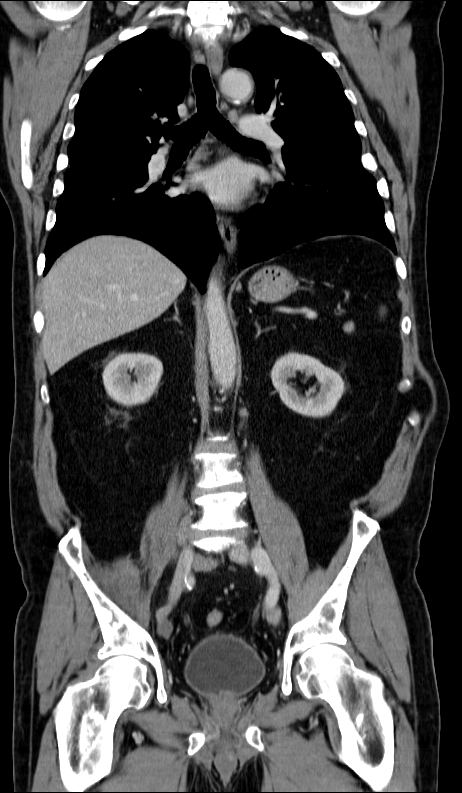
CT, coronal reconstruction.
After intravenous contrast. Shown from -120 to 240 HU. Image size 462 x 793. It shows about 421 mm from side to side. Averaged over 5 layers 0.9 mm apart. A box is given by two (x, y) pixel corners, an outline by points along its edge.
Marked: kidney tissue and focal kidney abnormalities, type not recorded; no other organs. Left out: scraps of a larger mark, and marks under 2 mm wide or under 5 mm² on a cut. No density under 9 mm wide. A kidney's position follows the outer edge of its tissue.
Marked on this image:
The right renal parenchyma is at (100, 350)-(165, 409). Left kidney (269, 351)-(346, 420).
The right kidney shows no marked focal abnormality here.